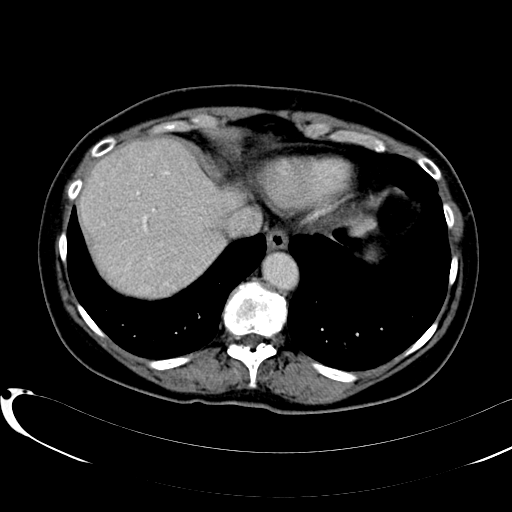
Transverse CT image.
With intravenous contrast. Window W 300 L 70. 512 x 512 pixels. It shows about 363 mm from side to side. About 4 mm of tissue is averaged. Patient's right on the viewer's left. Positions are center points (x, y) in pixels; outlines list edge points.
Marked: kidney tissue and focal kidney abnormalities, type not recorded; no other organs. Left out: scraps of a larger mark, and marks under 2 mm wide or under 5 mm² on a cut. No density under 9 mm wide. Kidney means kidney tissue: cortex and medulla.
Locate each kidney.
No kidney is on this slice, which lies about 4 cm above the level of the kidneys.
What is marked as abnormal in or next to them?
None.